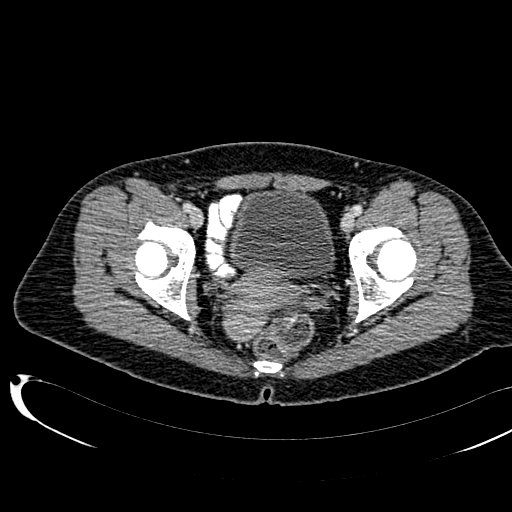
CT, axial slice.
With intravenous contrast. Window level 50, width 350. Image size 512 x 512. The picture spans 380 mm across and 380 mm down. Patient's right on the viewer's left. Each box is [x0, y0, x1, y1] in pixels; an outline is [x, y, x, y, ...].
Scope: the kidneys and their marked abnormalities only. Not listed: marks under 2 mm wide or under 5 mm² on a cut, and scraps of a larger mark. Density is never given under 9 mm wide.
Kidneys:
This slice is roughly 15 cm below the level of the kidneys and shows no kidney.